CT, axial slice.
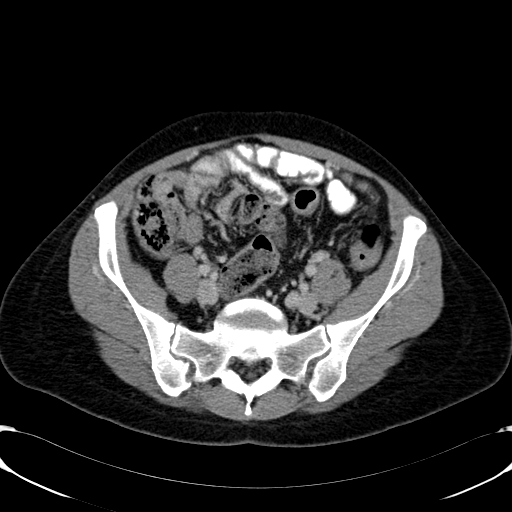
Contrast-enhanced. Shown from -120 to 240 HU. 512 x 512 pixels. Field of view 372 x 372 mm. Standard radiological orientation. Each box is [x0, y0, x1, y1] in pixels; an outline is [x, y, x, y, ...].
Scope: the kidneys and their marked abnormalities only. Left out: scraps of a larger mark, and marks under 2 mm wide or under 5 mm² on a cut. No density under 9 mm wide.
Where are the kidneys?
This slice is roughly 6 cm below the level of the kidneys and shows no kidney.
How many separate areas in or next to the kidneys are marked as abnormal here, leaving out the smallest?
None.